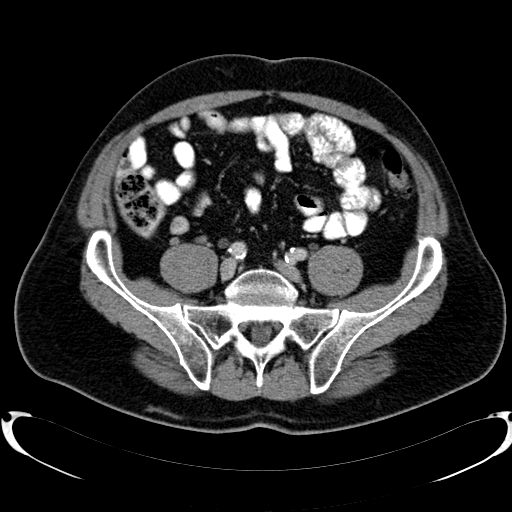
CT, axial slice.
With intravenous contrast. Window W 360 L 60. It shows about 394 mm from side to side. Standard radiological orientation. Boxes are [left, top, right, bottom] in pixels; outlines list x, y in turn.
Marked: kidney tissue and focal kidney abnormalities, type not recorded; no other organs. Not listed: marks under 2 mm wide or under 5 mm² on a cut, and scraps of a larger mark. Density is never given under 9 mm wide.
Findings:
No kidney is on this slice, which lies roughly 7 cm below the level of the kidneys.